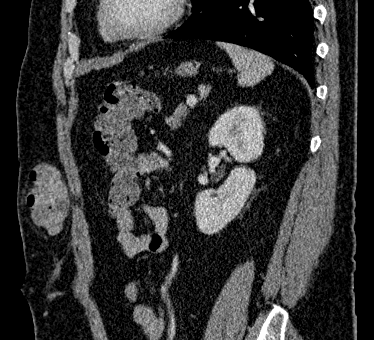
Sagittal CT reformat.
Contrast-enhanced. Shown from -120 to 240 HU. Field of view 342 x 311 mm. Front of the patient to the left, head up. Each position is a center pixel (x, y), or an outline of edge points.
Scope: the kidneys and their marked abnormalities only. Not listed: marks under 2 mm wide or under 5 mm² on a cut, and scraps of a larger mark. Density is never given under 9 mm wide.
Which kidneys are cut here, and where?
Left kidney tissue: in two parts, outline (236, 166) (249, 166) (251, 169) (255, 171) (255, 182) (252, 193) (240, 210) (239, 214) (231, 223) (229, 223) (226, 227) (216, 234) (204, 234) (199, 231) (196, 227) (195, 203) (197, 194) (200, 191) (211, 191) (212, 196) (213, 197) (215, 195) (215, 191) (219, 189) (219, 186) (226, 180) (232, 169) and outline (236, 106) (252, 106) (260, 114) (262, 118) (264, 129) (263, 149) (261, 154) (256, 159) (250, 162) (238, 162) (234, 160) (225, 146) (212, 146) (208, 139) (209, 129) (215, 121) (222, 114).
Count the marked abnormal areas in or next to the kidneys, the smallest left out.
None.
The left kidney shows no marked focal abnormality here.